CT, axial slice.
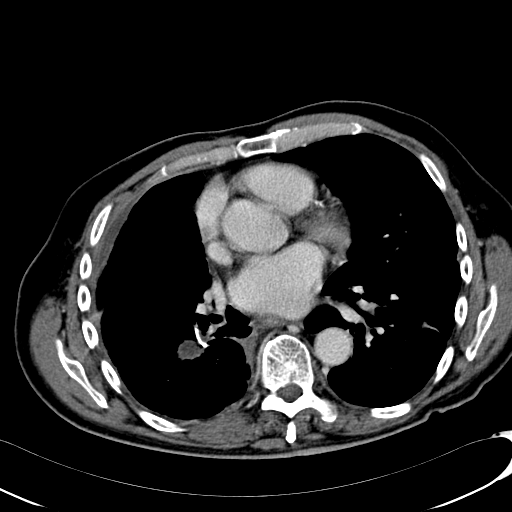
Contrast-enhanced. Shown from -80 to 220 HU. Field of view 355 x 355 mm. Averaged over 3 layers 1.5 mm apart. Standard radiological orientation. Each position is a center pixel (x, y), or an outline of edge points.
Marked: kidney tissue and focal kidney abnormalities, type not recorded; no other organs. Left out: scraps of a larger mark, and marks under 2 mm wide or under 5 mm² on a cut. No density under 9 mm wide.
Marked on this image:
No kidney is on this slice, which lies about 11 cm above the level of the kidneys.